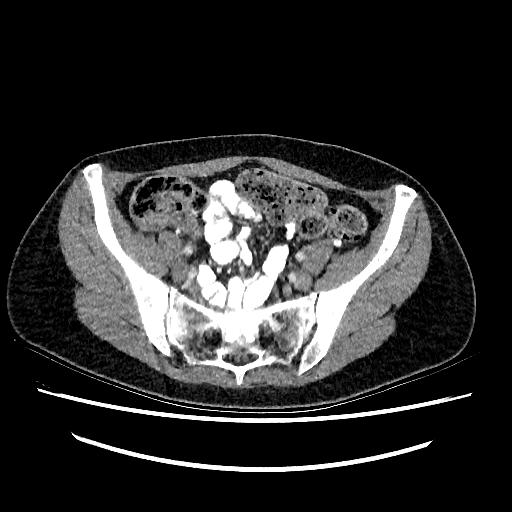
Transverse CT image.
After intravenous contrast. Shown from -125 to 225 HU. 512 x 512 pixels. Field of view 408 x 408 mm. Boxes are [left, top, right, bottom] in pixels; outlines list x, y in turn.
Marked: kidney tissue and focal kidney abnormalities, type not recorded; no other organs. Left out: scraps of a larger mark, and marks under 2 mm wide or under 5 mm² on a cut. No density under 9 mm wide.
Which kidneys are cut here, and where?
This slice is roughly 10 cm below the level of the kidneys and shows no kidney.
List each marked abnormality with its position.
None.